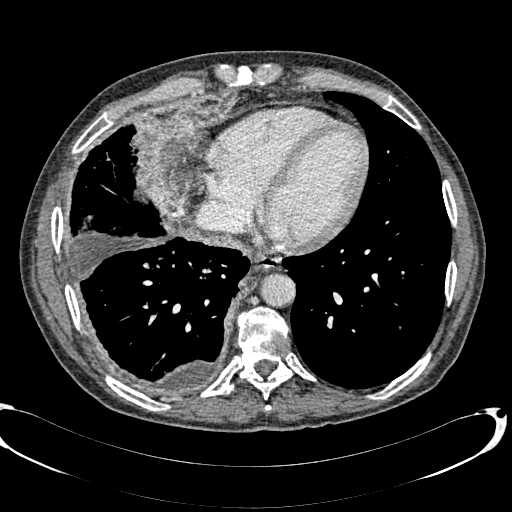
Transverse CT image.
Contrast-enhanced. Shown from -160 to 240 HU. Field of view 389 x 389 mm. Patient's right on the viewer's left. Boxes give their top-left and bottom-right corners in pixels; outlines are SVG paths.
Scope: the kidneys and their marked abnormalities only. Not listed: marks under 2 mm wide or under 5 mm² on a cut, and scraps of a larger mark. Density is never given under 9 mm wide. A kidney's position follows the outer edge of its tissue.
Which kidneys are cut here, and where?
This slice is about 8 cm above the level of the kidney and shows no kidney.
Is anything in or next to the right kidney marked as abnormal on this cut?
No.
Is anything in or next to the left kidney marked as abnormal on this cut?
No.